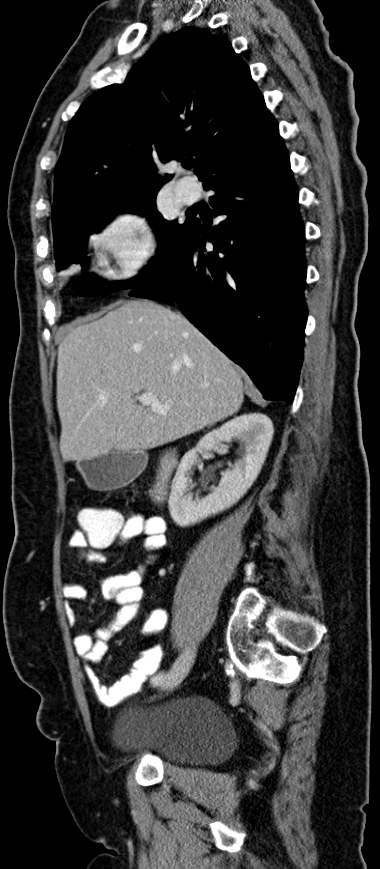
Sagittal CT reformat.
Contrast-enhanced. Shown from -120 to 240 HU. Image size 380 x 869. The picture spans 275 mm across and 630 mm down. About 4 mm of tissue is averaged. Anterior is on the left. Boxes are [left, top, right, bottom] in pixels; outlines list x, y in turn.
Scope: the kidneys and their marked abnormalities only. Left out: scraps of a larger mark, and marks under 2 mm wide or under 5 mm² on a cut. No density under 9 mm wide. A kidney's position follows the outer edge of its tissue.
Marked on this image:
Right kidney tissue: [166, 411, 276, 529].
No focal abnormality is marked in the right kidney on this image.